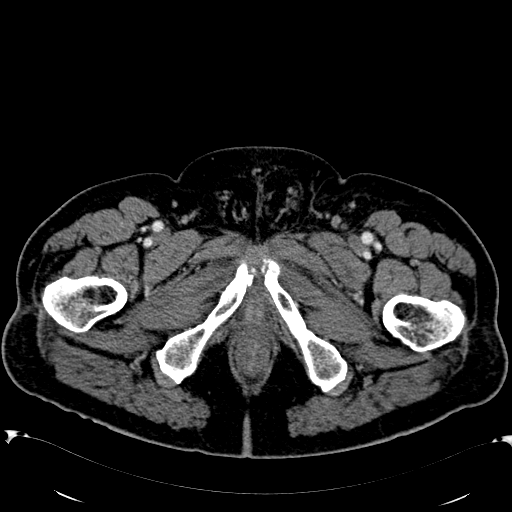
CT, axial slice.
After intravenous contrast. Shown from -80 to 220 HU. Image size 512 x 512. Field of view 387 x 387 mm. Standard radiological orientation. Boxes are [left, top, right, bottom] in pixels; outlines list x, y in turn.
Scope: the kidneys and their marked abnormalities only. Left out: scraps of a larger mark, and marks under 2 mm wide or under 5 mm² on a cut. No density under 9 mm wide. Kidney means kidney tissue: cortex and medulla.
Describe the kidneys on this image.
No kidney is on this slice, which lies roughly 23 cm below the level of the kidneys.